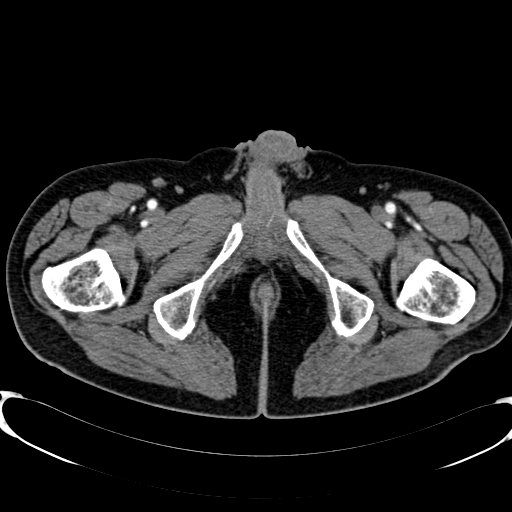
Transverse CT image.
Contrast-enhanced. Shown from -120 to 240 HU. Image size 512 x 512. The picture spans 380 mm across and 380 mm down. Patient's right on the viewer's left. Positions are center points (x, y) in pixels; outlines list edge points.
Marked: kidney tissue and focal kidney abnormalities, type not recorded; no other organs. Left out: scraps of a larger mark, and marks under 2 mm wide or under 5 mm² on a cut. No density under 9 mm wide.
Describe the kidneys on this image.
No kidney is on this slice, which lies about 24 cm below the level of the kidneys.